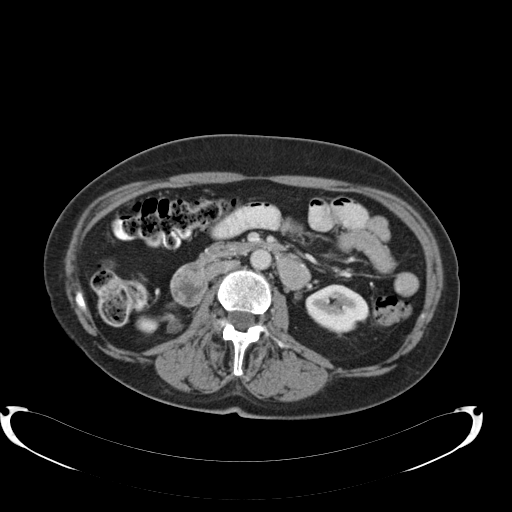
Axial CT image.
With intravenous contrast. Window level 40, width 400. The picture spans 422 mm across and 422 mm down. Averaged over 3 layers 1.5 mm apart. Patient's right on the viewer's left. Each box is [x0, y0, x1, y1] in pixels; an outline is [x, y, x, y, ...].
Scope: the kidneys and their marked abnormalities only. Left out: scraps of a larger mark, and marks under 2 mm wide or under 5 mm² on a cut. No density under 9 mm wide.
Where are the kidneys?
Right kidney tissue: outline [144, 317, 148, 319, 158, 321, 158, 328, 152, 332, 143, 331, 140, 328, 140, 326, 138, 325, 140, 322, 141, 318], at the level of its lower pole. Left kidney tissue: outline [330, 285, 342, 285, 350, 290, 357, 292, 359, 295, 363, 297, 366, 304, 368, 305, 368, 317, 362, 322, 359, 322, 354, 327, 354, 329, 346, 332, 332, 331, 327, 328, 324, 328, 323, 326, 315, 322, 308, 314, 306, 308, 307, 298, 314, 294, 315, 292, 327, 288]; the slice crosses its lower pole.
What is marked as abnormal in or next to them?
No focal abnormality is marked in either kidney on this image.